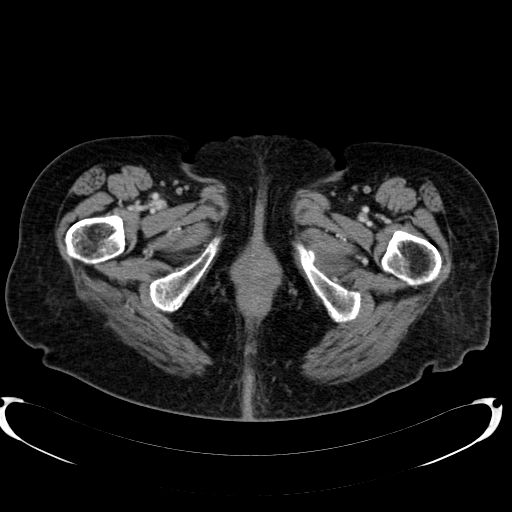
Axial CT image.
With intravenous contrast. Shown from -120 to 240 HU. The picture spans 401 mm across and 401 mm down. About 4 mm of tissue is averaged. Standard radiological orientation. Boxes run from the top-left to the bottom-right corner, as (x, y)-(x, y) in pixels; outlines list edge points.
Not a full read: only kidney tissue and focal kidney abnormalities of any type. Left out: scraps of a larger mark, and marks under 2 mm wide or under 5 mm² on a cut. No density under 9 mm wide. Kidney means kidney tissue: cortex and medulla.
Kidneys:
The slice lies below the level of the kidneys, by roughly 19 cm; no kidney tissue is cut.